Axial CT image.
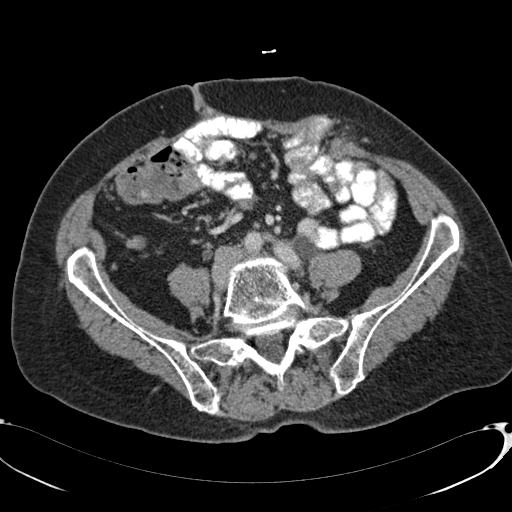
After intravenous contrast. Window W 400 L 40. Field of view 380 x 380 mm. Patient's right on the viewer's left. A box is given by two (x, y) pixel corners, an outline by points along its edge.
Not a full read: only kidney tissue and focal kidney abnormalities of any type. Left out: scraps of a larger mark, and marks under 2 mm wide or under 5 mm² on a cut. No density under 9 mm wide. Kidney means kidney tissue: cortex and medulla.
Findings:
No kidney is on this slice, which lies less than 3 cm below the level of the kidneys.